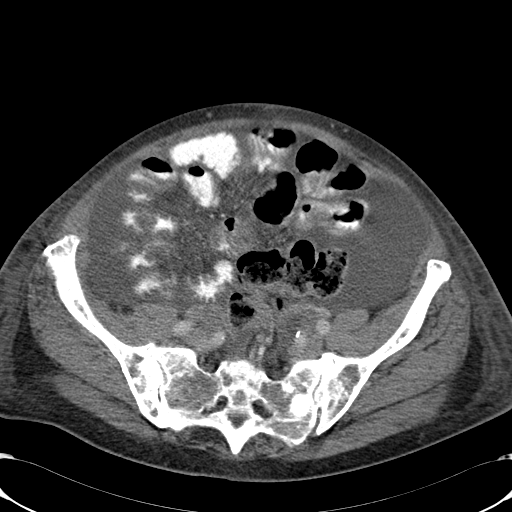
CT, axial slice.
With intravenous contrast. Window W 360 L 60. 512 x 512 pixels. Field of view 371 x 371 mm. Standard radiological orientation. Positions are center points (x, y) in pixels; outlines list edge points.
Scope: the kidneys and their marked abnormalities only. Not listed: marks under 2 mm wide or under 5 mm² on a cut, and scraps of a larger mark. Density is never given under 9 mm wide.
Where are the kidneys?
The slice lies below the level of the kidneys, by roughly 7 cm; no kidney tissue is cut.
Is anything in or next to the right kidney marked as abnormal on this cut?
No.
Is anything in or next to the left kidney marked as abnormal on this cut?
No.